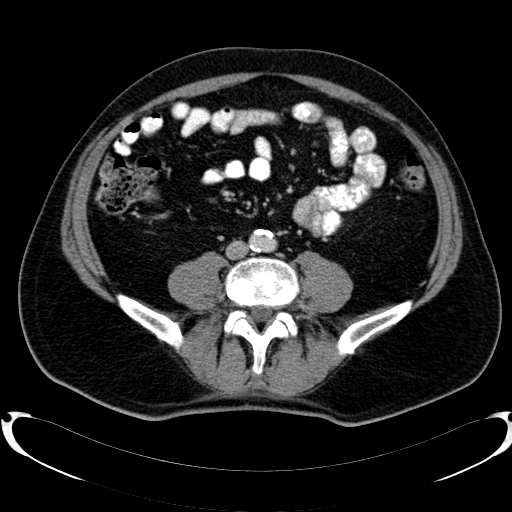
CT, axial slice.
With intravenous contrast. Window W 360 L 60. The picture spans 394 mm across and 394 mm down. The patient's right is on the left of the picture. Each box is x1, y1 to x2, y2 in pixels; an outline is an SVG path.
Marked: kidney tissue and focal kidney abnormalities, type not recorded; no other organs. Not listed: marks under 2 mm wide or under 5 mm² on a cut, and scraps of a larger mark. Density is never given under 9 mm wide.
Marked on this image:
The slice lies below the level of the kidneys, by roughly 3 cm; no kidney tissue is cut.